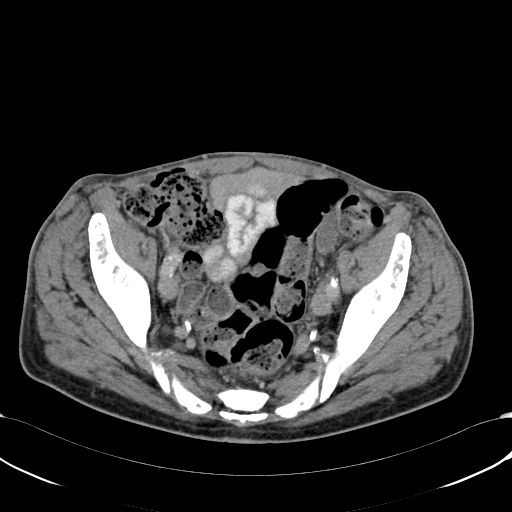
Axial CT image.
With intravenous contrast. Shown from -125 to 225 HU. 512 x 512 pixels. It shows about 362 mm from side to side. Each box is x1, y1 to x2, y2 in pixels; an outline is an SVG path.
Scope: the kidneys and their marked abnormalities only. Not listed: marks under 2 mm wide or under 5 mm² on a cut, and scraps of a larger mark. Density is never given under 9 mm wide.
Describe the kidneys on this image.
This slice is about 10 cm below the level of the kidneys and shows no kidney.